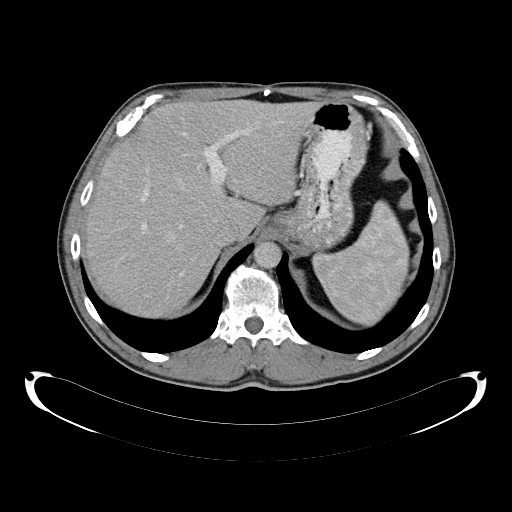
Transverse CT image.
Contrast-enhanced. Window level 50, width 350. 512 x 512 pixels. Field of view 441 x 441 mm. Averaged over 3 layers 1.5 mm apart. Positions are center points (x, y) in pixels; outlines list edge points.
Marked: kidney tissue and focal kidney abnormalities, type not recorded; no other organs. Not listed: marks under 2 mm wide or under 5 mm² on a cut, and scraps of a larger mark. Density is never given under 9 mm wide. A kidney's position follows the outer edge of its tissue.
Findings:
This slice is less than 3 cm above the level of the kidneys and shows no kidney.